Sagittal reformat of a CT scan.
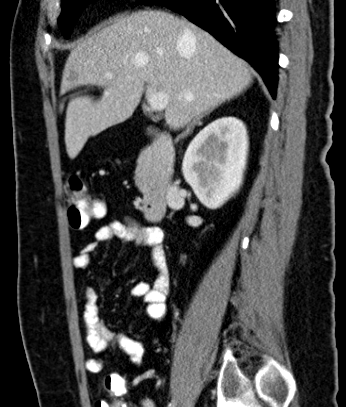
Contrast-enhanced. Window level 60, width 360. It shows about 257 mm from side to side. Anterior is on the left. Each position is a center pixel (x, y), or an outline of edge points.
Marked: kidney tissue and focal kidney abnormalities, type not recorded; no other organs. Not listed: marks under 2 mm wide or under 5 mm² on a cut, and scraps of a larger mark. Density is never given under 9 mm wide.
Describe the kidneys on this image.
Right kidney tissue: outline (229, 116) (242, 121) (248, 129) (250, 143) (248, 149) (250, 155) (247, 160) (245, 180) (239, 187) (235, 195) (224, 202) (219, 208) (209, 209) (199, 201) (182, 175) (182, 158) (190, 142) (200, 129) (215, 120).
The right kidney shows no marked lesion here.